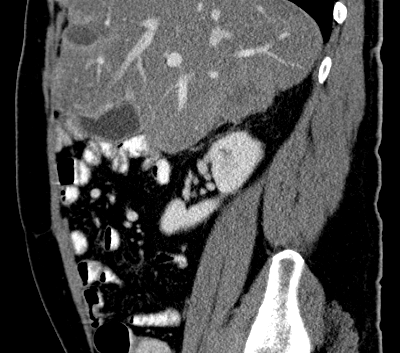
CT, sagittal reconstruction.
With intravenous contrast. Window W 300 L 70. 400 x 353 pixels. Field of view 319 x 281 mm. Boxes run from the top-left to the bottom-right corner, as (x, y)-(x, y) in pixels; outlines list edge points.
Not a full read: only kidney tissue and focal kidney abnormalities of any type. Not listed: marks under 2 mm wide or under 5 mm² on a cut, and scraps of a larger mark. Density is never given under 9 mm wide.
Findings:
Right kidney tissue: in two parts, outline (174, 200) (183, 201) (188, 209) (191, 206) (197, 205) (204, 201) (216, 201) (217, 206) (208, 216) (195, 225) (172, 234) (167, 234) (163, 230) (163, 217) (166, 209) and outline (236, 131) (245, 132) (251, 138) (257, 141) (260, 145) (262, 153) (258, 162) (244, 182) (233, 192) (223, 194) (219, 191) (218, 186) (215, 183) (210, 161) (210, 149) (219, 139) (221, 139) (231, 132).
No focal abnormality is marked in the right kidney on this image.